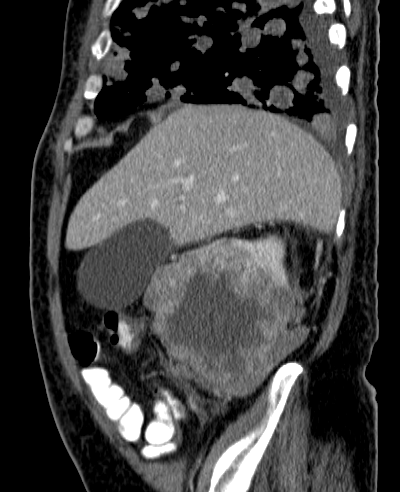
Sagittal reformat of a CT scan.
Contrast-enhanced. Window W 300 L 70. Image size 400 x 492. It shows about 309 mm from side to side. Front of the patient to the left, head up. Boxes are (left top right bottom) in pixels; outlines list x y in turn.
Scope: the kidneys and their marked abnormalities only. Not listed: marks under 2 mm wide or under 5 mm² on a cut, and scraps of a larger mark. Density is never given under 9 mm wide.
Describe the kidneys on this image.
Right kidney tissue: outline (267 237 274 237 280 239 283 242 283 264 287 274 287 279 291 287 290 288 276 286 276 281 274 280 273 276 268 273 265 267 262 265 250 264 252 261 253 253 251 251 244 247 238 247 234 245 234 241 237 239 246 241 256 241 259 239 265 239).
130 mm focal lesion of the right kidney, outline (225 237 235 238 235 244 237 246 246 247 249 250 253 251 252 262 248 263 260 264 265 266 266 269 273 275 278 286 283 286 285 288 292 288 300 286 308 292 306 296 304 305 306 312 296 324 296 325 299 327 308 327 308 338 293 352 280 360 277 366 272 369 270 373 265 377 266 381 260 386 259 389 246 395 245 398 234 397 232 395 222 395 218 391 210 390 209 387 205 387 203 383 199 383 194 379 183 379 181 380 186 383 173 383 170 375 163 371 163 368 166 366 164 362 168 360 166 358 166 352 160 340 157 338 156 335 153 334 154 332 149 325 154 319 154 315 156 314 156 313 145 303 145 292 147 286 151 281 151 276 155 273 158 266 164 266 166 264 173 264 178 262 179 257 183 253 188 253 194 249 199 249 201 247 207 247 213 241); mean about 40 HU, darker than the nearby kidney tissue (about 105 HU).